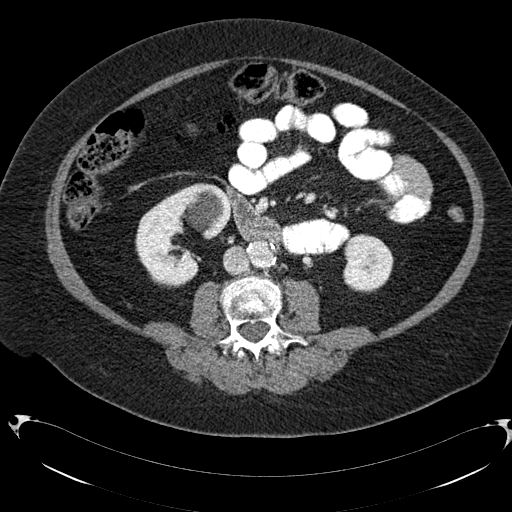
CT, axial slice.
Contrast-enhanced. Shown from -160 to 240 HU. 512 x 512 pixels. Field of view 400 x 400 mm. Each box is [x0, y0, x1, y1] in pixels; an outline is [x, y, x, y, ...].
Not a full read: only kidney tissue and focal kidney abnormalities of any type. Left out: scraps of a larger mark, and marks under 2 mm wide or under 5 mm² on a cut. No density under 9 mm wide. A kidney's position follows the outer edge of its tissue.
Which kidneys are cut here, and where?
Right kidney tissue: outline [196, 184, 210, 184, 216, 186, 220, 188, 228, 196, 231, 205, 230, 219, 227, 222, 226, 226, 217, 236, 206, 237, 203, 230, 205, 228, 208, 228, 218, 216, 220, 213, 220, 206, 216, 198, 208, 193, 197, 198, 190, 208, 188, 207, 180, 215, 178, 220, 171, 227, 169, 232, 169, 252, 177, 258, 180, 258, 182, 255, 189, 253, 196, 264, 196, 273, 190, 280, 177, 286, 171, 286, 169, 284, 158, 282, 152, 277, 148, 271, 138, 251, 137, 236, 140, 222, 149, 211, 164, 201, 166, 198, 172, 196, 175, 193, 187, 187]. Left kidney [342, 234, 395, 293], cut through its lower pole.
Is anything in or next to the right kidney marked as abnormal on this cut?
Yes. 2.9 x 2.4 cm focal abnormality of the right kidney, anteromedial part, outline [207, 193, 216, 197, 220, 205, 220, 214, 209, 228, 199, 230, 194, 228, 189, 222, 188, 212, 190, 206, 194, 200, 199, 196]; attenuation near 10 HU, close to water in density.
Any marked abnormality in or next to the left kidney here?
None to list on this cut.